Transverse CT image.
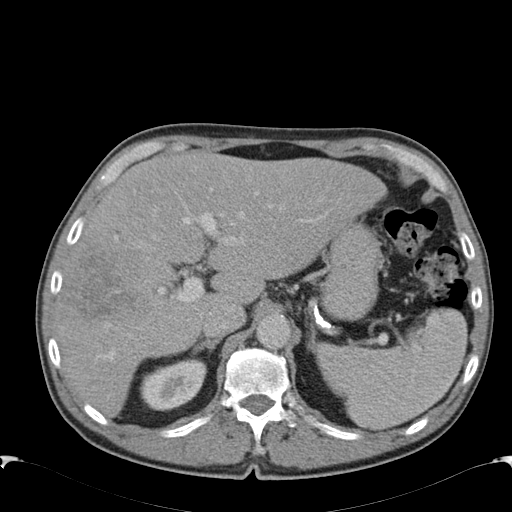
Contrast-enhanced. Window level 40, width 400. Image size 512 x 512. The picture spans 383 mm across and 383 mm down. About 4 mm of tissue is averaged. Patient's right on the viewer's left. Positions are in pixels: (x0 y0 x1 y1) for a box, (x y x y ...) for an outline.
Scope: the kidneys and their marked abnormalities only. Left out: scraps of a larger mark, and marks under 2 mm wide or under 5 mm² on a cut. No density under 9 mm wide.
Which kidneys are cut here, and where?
Right kidney tissue: (140 359 207 411); the slice crosses its upper pole. No left kidney on this image.
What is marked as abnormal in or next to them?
No lesion is recorded in the right kidney on this cut.